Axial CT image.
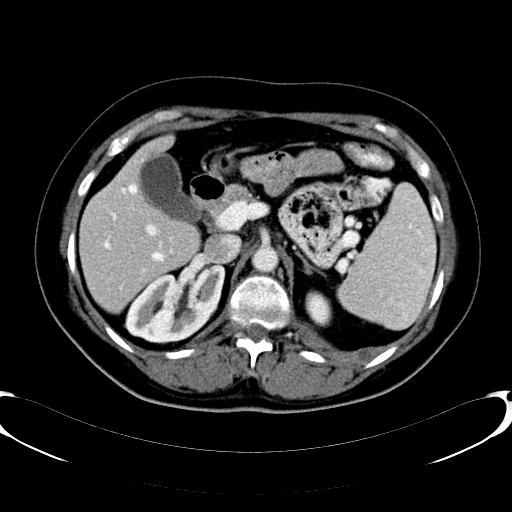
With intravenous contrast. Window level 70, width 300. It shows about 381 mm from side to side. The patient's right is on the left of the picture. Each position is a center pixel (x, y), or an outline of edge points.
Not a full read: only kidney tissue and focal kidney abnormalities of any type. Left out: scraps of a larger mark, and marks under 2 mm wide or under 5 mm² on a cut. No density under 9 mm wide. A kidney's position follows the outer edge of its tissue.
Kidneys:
Right kidney tissue: outline (211, 266) (222, 266) (225, 270) (225, 278) (219, 304) (215, 312) (212, 314) (207, 323) (203, 327) (195, 333) (179, 341) (162, 343) (151, 343) (147, 339) (134, 335) (130, 332) (126, 326) (126, 321) (132, 304) (140, 293) (152, 282) (165, 276) (173, 276) (176, 279) (177, 290) (176, 293) (172, 296) (172, 311) (174, 312) (174, 315) (176, 316) (183, 312) (199, 297) (199, 291) (196, 285) (198, 282) (198, 278) (204, 270) (210, 268), at the level of its mid portion. Left kidney tissue: outline (312, 294) (320, 294) (327, 301) (330, 306) (330, 319) (324, 325) (317, 324) (308, 312) (307, 300), at the level of its upper pole.
No focal abnormality is marked in either kidney on this image.